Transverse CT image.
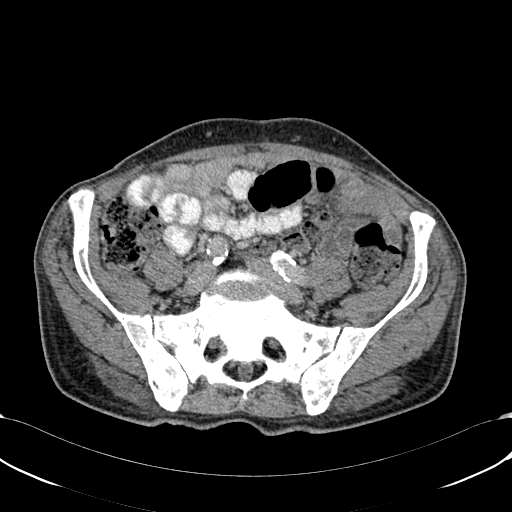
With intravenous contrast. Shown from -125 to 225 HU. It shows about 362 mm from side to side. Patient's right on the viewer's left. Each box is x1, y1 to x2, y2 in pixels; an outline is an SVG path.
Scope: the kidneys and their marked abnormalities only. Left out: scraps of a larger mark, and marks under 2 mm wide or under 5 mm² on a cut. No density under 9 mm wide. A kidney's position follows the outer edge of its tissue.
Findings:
No kidney is on this slice, which lies roughly 6 cm below the level of the kidneys.